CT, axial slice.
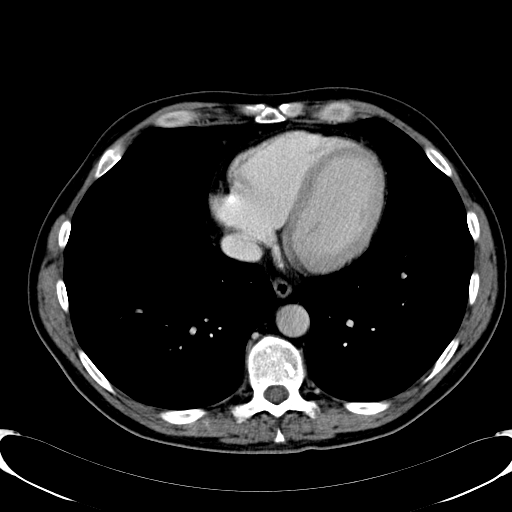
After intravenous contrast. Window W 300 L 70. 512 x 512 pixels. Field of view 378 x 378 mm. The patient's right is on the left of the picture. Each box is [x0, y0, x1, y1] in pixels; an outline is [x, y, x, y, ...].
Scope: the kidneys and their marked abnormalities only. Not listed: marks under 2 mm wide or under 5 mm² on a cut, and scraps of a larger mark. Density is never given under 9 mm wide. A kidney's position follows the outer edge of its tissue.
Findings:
This slice is roughly 8 cm above the level of the kidney and shows no kidney.